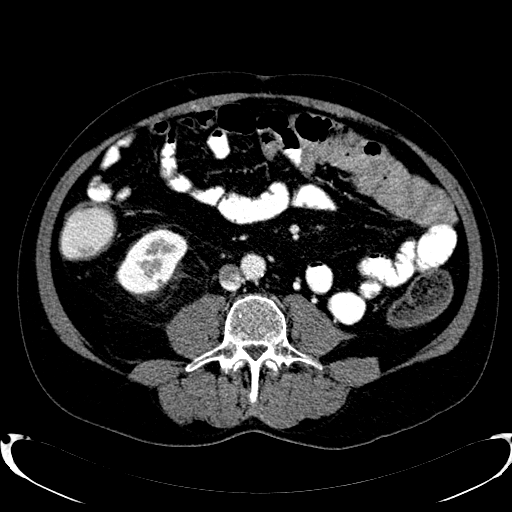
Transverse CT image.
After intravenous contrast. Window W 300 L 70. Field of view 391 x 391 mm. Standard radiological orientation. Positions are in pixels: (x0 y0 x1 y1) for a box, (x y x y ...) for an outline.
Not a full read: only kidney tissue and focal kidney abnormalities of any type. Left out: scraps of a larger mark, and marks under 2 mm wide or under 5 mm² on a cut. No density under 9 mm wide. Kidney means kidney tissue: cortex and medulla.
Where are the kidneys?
Right kidney tissue: outline (160 229 169 230 170 232 179 234 180 236 185 238 187 242 186 253 181 259 181 261 177 264 177 267 175 268 172 278 164 287 159 289 157 292 150 293 149 295 136 295 135 293 128 291 120 284 118 278 119 268 122 265 124 259 126 258 128 251 137 241 146 236 147 234 155 232 156 230), cut through its lower third. The left kidney is not seen on this cut.
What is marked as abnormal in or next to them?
Right renal focal lesion, at (156 278 163 285); smaller than 5 mm in this plane.